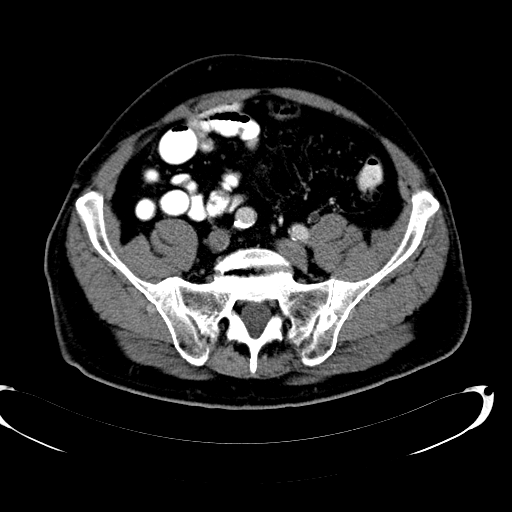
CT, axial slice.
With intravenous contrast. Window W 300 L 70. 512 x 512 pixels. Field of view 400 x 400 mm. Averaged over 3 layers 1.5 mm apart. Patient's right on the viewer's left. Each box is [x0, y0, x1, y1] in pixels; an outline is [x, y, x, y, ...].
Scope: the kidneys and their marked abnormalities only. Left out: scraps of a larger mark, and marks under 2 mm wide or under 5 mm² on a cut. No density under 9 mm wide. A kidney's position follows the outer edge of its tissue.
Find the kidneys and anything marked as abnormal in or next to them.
This slice is roughly 7 cm below the level of the kidney and shows no kidney.